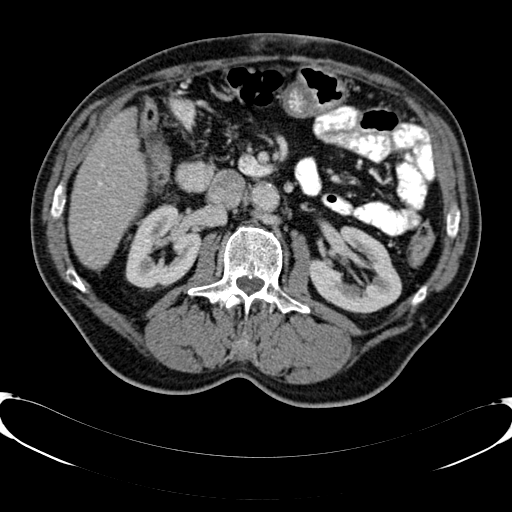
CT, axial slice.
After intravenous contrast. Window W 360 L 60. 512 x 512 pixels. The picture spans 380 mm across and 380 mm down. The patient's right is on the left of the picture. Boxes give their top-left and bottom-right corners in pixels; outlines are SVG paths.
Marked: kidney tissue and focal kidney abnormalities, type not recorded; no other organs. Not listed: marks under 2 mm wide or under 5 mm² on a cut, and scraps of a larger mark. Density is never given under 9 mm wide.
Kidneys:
Right kidney x1=125 y1=199 x2=203 y2=289. Left kidney x1=308 y1=224 x2=404 y2=315, at the level of its mid portion.
Right renal focal abnormality, at x1=171 y1=194 x2=181 y2=202; seen only at its margin on this cut.
The left kidney shows no marked focal abnormality here.